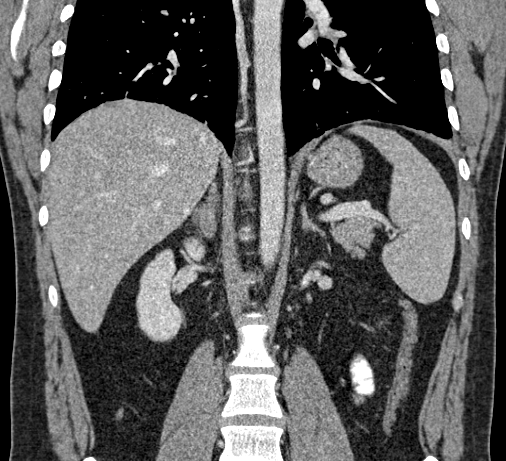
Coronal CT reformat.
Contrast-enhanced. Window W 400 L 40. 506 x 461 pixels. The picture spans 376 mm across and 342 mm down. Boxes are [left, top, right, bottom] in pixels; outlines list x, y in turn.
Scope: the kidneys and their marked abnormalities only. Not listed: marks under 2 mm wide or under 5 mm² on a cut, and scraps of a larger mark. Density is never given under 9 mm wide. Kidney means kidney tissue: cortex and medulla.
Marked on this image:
Right kidney tissue: in two parts, outline [164, 251, 171, 252, 175, 268, 168, 297, 181, 313, 182, 322, 181, 326, 175, 335, 167, 340, 158, 341, 148, 335, 140, 325, 140, 316, 137, 304, 139, 299, 139, 293, 142, 287, 143, 275, 146, 269, 152, 260] and outline [189, 240, 195, 241, 204, 248, 204, 254, 200, 259, 193, 259, 191, 257, 188, 248, 186, 246]. No left kidney on this image.
The right kidney shows no marked abnormality here.